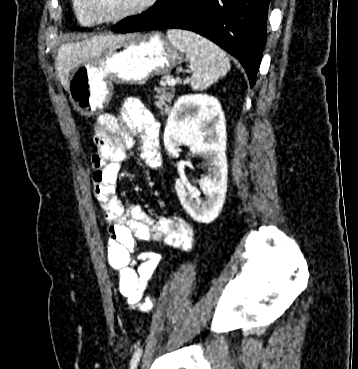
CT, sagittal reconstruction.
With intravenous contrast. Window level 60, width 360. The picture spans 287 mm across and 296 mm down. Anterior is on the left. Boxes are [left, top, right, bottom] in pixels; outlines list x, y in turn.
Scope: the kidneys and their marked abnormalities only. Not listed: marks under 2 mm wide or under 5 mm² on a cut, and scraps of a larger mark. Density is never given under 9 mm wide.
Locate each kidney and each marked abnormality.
Left kidney tissue: [162, 91, 230, 226].
The left kidney shows no marked focal lesion here.